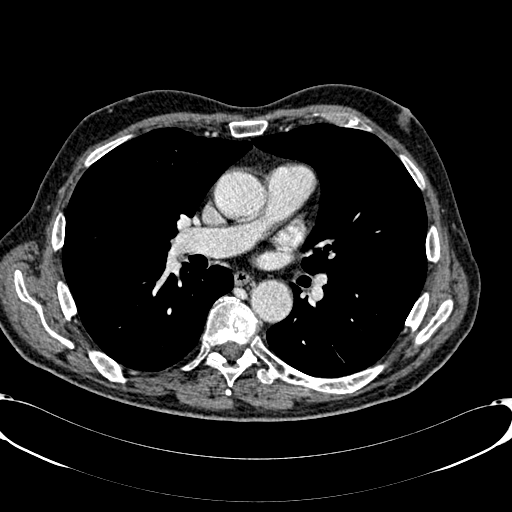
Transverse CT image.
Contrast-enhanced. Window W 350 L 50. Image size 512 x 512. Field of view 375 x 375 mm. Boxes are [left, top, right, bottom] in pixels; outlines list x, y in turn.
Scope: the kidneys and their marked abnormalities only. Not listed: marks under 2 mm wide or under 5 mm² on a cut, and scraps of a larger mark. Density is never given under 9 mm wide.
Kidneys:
The slice lies above the level of the kidneys, by roughly 14 cm; no kidney tissue is cut.